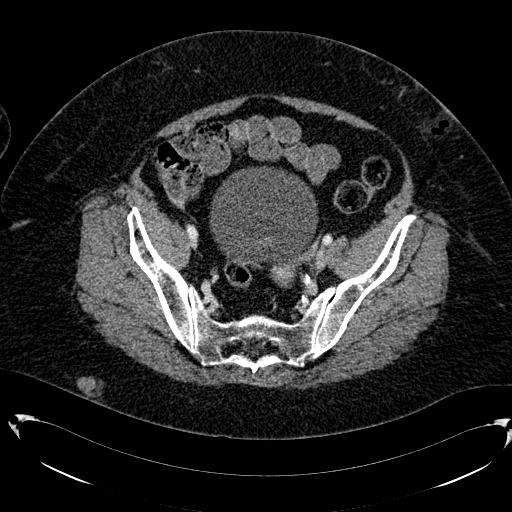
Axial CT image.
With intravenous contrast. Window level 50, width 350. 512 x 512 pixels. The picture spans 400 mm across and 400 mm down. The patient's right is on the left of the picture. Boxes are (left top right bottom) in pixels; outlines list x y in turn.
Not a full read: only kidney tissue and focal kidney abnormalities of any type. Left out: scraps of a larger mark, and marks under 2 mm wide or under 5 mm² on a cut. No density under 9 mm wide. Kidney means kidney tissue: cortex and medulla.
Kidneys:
No kidney is on this slice, which lies about 8 cm below the level of the kidneys.